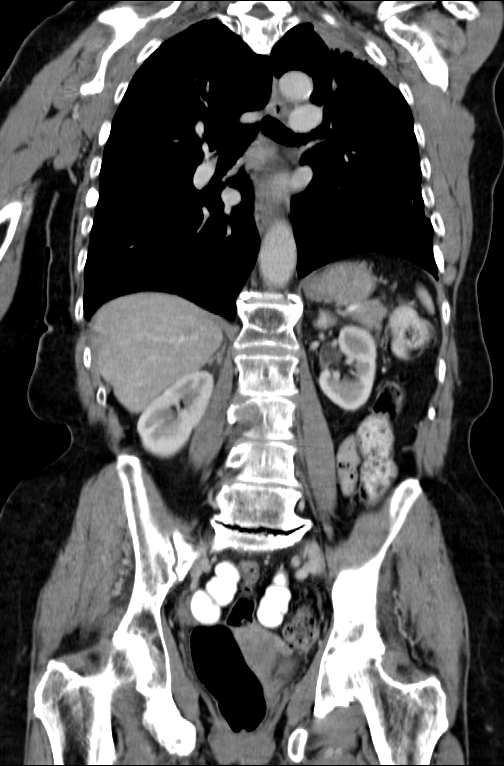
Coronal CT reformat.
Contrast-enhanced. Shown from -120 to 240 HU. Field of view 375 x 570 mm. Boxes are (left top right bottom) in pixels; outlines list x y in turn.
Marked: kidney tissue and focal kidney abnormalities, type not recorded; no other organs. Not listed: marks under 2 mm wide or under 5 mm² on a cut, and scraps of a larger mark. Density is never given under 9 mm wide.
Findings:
The right renal parenchyma is at (135 369 215 459). Left kidney tissue: in two parts, outline (347 326 358 327 371 337 371 341 375 345 375 373 372 388 367 401 355 411 348 411 334 403 323 391 319 384 319 377 324 372 330 372 333 377 344 382 350 382 356 378 354 375 350 374 355 368 356 364 348 355 341 350 339 346 340 332) and (318 311 333 329).
No abnormality is recorded in either kidney on this cut.